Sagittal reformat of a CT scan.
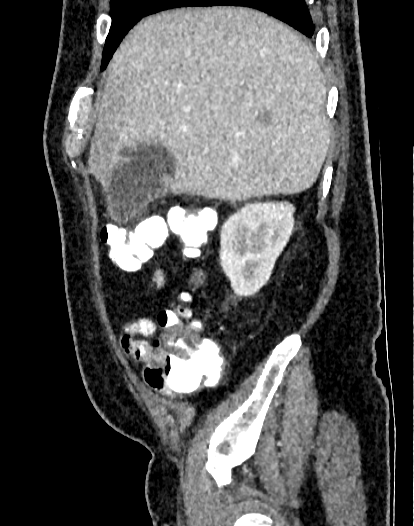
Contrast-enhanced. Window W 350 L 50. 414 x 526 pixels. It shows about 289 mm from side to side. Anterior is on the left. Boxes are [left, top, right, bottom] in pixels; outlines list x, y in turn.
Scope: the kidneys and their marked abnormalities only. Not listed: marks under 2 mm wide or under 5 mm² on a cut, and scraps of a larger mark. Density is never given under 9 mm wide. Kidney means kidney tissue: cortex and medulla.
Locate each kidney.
Right kidney tissue: outline [255, 203, 291, 204, 295, 209, 295, 228, 285, 248, 279, 256, 278, 260, 276, 261, 269, 279, 254, 295, 240, 296, 236, 294, 232, 284, 220, 265, 220, 232, 225, 222, 231, 215, 244, 206].
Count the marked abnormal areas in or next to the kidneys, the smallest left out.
One.
- Right renal focal lesion, at [191, 271, 204, 287]; only its edge is cut here.